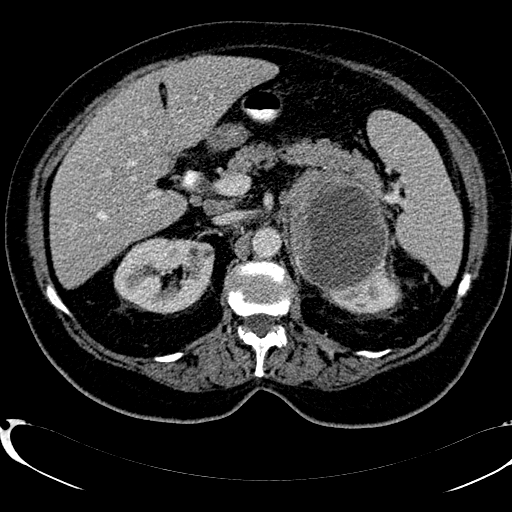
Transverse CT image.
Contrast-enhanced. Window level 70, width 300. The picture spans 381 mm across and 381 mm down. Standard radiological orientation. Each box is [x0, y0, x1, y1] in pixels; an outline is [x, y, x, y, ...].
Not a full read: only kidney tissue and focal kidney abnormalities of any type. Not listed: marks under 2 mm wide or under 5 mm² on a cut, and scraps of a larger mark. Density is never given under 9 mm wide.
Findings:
Right kidney tissue: outline [153, 239, 168, 239, 169, 241, 183, 239, 184, 241, 207, 243, 212, 247, 212, 250, 208, 249, 204, 252, 204, 254, 208, 259, 214, 257, 214, 267, 210, 282, 208, 283, 206, 290, 204, 291, 199, 300, 194, 304, 190, 305, 188, 308, 178, 310, 175, 313, 157, 313, 153, 312, 152, 310, 146, 310, 141, 308, 140, 306, 134, 304, 133, 302, 129, 302, 118, 293, 116, 289, 116, 283, 114, 282, 118, 267, 120, 266, 126, 255, 134, 247, 139, 246, 142, 243, 152, 241]. Left kidney tissue: outline [372, 273, 386, 274, 388, 280, 398, 289, 399, 300, 394, 306, 392, 306, 391, 308, 381, 310, 380, 312, 364, 314, 349, 312, 348, 310, 341, 308, 333, 302, 332, 293, 336, 293, 339, 290, 351, 288, 358, 284, 359, 282, 365, 280].
| Finding and side | Description | Size on this cut | Attenuation | Position |
|---|---|---|---|---|
| lesion, right kidney | anteromedial part | 0.8 x 0.7 cm | - | [188, 243, 201, 255] |
| lesion, right kidney | medial part | 0.7 x 0.6 cm | - | [203, 248, 214, 260] |
| mass next to the left kidney | more likely adrenal than renal | 9.0 x 7.5 cm | attenuation near 30 HU, lower than the kidney tissue beside it (about 100 HU) | outline [322, 171, 333, 172, 347, 177, 365, 188, 373, 196, 377, 203, 385, 229, 385, 245, 380, 265, 366, 280, 341, 290, 326, 290, 315, 285, 301, 272, 293, 255, 291, 236, 291, 223, 293, 216, 293, 210, 290, 203, 291, 188, 294, 183, 303, 175] |